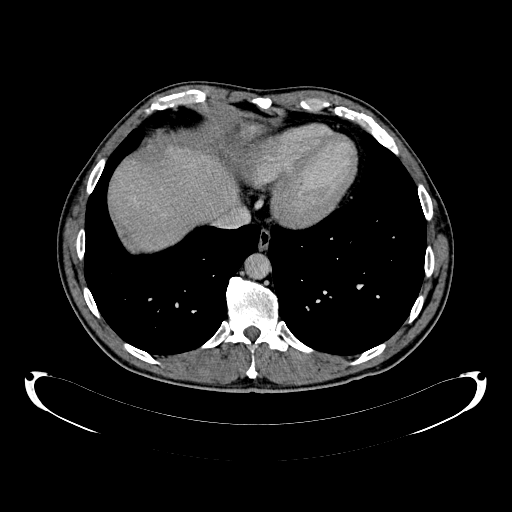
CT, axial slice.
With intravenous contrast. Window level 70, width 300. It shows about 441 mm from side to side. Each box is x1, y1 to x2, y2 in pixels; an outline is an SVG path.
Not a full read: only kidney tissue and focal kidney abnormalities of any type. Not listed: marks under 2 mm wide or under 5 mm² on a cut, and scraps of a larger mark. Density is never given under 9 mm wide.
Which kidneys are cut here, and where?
The slice lies above the level of the kidneys, by roughly 6 cm; no kidney tissue is cut.
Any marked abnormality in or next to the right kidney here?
No.
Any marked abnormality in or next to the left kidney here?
No.